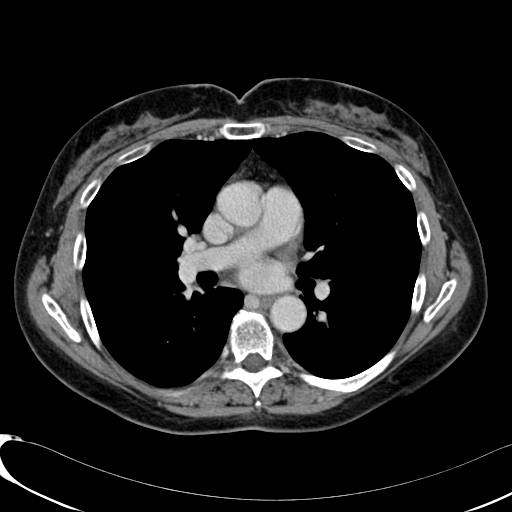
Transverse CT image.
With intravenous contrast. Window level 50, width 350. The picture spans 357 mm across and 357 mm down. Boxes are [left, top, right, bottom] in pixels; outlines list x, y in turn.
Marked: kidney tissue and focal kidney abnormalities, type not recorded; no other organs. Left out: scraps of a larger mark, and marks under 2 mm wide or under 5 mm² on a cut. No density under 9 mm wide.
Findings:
No kidney is on this slice, which lies about 14 cm above the level of the kidneys.